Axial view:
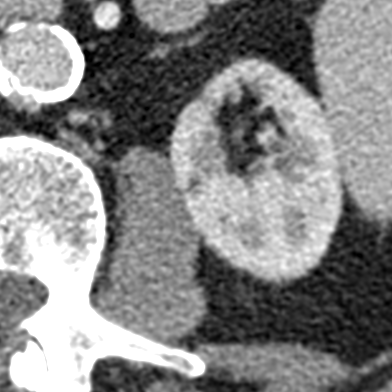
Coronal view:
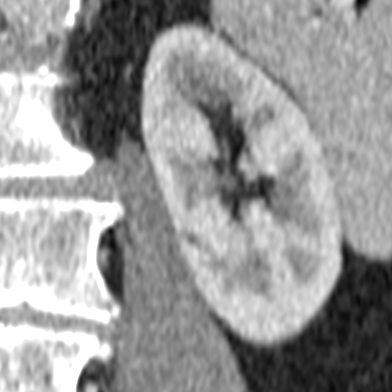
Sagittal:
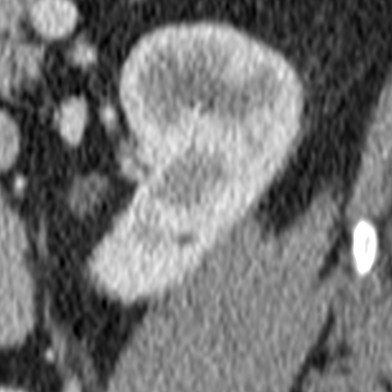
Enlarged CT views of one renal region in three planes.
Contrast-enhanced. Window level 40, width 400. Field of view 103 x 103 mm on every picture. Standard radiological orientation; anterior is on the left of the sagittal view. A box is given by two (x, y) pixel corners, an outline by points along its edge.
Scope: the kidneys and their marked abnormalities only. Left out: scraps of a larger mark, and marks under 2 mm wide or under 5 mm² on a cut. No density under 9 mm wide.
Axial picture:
The left renal parenchyma is at (164, 55)-(344, 283).
Focal abnormality of the left kidney, at (184, 176)-(203, 195); under 5 mm on this cut.
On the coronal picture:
The left renal parenchyma is at (136, 18)-(344, 348).
Focal abnormality of the left kidney, at (183, 230)-(202, 246); under 5 mm on this cut.
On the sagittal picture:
Left kidney (84, 18)-(305, 306).
Left renal focal abnormality, at (177, 230)-(196, 246); smaller than 5 mm in this plane.
The focal abnormality at (184, 176)-(203, 195) (axial), (183, 230)-(202, 246) (coronal) and (177, 230)-(196, 246) (sagittal) is one and the same: left kidney, medial interpolar region, axial size under 5 mm.